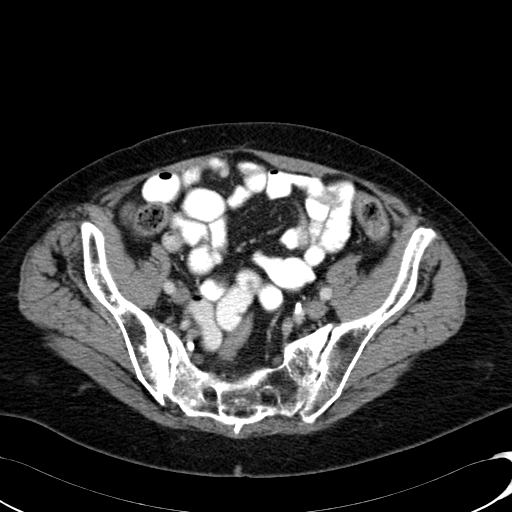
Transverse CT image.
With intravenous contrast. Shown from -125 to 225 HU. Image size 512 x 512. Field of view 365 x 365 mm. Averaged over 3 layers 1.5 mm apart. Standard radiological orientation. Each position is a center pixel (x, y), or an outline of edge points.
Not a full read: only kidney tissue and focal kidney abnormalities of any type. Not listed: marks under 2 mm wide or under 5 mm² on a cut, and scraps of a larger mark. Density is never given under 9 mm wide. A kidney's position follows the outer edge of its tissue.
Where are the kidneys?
The slice lies below the level of the kidneys, by roughly 7 cm; no kidney tissue is cut.
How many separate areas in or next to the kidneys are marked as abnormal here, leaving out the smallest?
None.